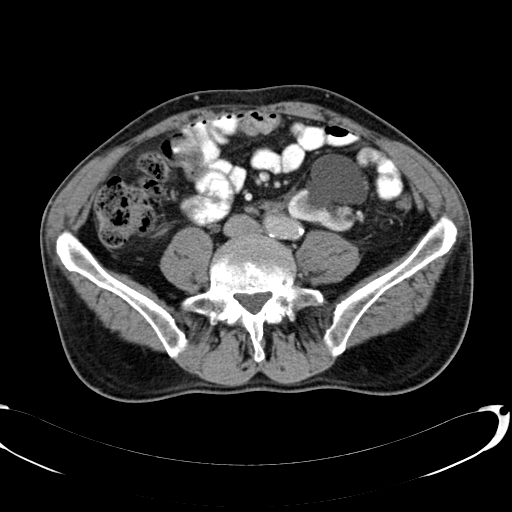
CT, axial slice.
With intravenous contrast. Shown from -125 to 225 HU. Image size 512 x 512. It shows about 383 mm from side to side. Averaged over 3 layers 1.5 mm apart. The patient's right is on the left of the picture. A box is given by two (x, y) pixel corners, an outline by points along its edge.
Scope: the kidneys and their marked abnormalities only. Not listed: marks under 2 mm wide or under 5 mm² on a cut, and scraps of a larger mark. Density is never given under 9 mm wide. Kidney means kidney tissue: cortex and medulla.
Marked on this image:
The right kidney is barely touched by this cut. Left kidney (287, 189)-(357, 232).
- The left kidney has a lesion of 6 mm, lateral part, at (345, 213)-(355, 222).